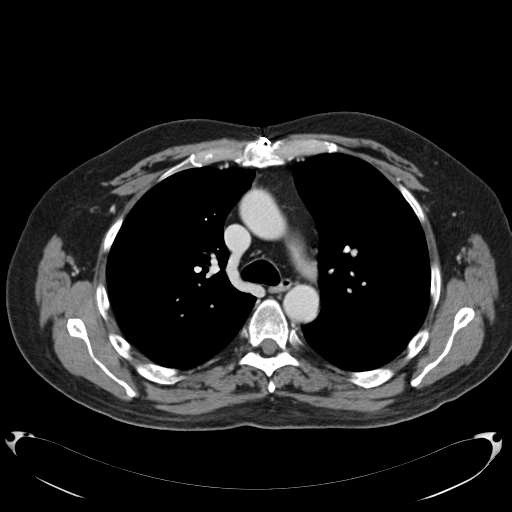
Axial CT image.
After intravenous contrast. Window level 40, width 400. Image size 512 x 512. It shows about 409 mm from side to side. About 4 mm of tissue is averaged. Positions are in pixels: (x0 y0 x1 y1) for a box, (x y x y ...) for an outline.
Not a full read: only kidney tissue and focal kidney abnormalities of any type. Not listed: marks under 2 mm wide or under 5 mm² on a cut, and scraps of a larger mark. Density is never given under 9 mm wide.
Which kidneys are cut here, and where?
This slice is about 16 cm above the level of the kidneys and shows no kidney.
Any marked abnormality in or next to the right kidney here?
No.
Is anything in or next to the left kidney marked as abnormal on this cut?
No.